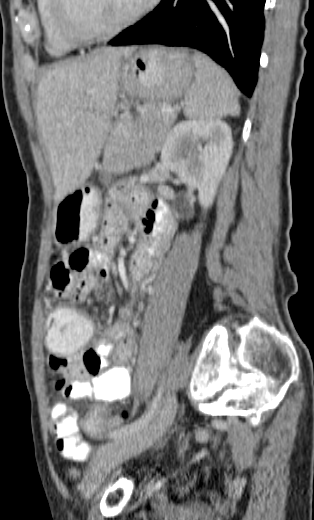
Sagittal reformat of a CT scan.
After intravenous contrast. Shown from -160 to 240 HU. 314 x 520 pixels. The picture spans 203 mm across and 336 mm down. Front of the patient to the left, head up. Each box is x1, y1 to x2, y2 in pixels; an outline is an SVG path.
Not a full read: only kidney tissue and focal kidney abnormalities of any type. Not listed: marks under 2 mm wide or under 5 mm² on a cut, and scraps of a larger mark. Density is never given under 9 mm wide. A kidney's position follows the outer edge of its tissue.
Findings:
Left kidney x1=158 y1=116 x2=235 y2=213.
No focal abnormality is marked in the left kidney on this image.